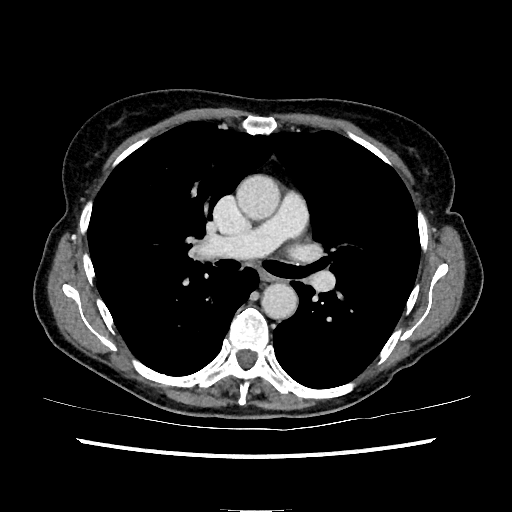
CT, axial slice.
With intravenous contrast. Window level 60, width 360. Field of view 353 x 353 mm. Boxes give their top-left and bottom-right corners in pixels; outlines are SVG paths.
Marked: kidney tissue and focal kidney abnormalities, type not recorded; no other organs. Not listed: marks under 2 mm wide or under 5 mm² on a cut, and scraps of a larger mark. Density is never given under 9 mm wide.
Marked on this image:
No kidney is on this slice, which lies about 15 cm above the level of the kidneys.